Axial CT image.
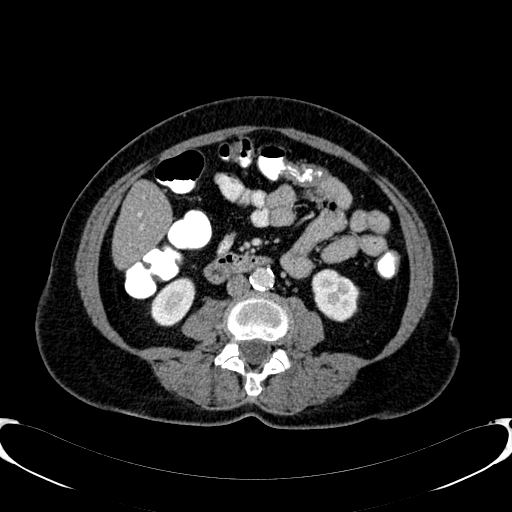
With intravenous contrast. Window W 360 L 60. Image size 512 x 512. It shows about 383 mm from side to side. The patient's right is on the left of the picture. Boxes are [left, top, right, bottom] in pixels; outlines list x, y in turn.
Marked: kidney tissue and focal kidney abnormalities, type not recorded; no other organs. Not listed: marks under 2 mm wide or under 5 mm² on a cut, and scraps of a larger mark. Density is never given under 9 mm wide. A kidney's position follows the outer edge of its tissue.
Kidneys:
The right renal parenchyma is at [149, 276, 197, 328], cut through its lower pole. Left kidney tissue: [311, 268, 362, 323]; the slice crosses its lower pole.
The right kidney shows no marked abnormality here.